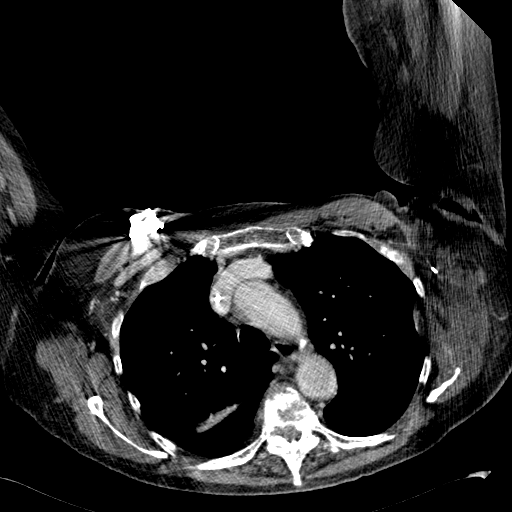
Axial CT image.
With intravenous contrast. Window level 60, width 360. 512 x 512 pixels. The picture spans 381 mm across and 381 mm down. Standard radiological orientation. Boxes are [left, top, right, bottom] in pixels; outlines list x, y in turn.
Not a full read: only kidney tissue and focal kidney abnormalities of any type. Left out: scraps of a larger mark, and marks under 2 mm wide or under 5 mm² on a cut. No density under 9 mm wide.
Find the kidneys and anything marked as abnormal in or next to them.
No kidney is on this slice, which lies roughly 15 cm above the level of the kidneys.